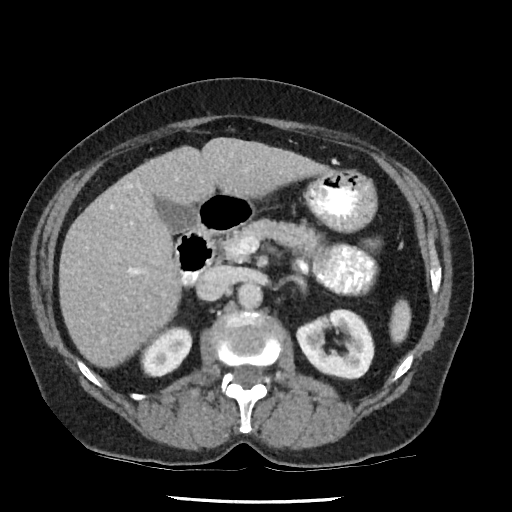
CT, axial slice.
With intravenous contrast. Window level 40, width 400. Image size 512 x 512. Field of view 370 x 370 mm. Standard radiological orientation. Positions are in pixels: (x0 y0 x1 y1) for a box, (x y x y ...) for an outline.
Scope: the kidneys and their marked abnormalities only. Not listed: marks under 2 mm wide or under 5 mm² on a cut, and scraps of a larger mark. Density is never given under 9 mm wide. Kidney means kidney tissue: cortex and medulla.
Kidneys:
Right kidney tissue: outline (175 328 185 329 191 334 191 348 189 352 182 359 177 367 170 372 160 376 148 374 143 366 143 355 158 337 167 331), at the level of its upper pole. Left kidney tissue: outline (336 310 346 310 355 313 362 319 366 325 374 347 371 365 368 370 358 378 350 379 344 377 336 377 318 369 310 362 302 351 299 342 297 341 298 329 306 324 321 320 324 323 322 329 322 352 326 356 331 352 335 352 339 356 342 356 343 358 350 350 348 347 348 342 350 339 348 335 347 336 341 329 334 327 330 322 332 313).
No focal abnormality is marked in either kidney on this image.